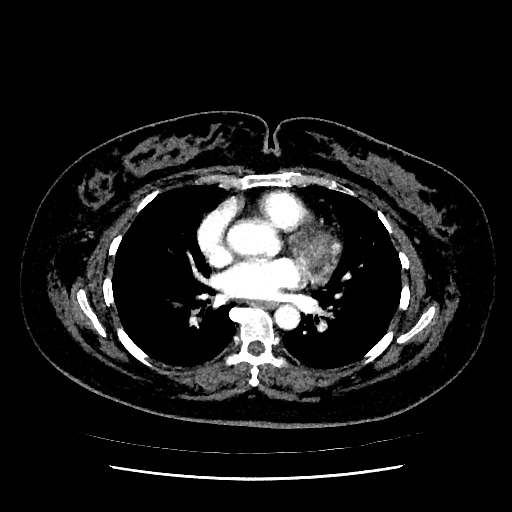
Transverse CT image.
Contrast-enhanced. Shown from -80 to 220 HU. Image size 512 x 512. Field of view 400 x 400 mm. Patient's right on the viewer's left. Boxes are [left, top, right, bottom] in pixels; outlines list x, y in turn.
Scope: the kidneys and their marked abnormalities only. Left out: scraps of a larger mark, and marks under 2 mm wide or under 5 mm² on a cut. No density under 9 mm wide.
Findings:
No kidney is on this slice, which lies about 11 cm above the level of the kidneys.